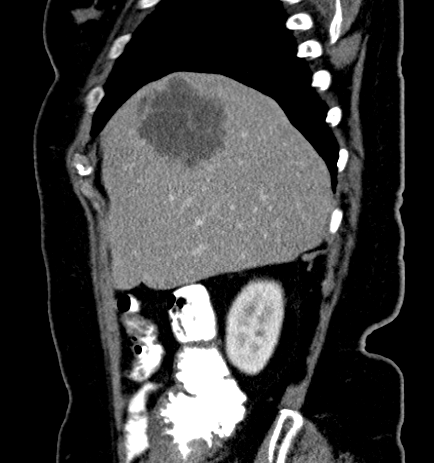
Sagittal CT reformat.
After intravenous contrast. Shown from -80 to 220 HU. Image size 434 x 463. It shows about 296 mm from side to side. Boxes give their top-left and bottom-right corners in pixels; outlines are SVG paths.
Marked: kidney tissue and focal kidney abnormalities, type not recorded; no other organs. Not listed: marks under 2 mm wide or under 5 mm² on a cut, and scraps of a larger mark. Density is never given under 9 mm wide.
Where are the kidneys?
Right kidney tissue: outline M257 280H268L279 284L283 291V321L279 339L266 365L259 372L248 374L240 371L235 367L230 361L227 354V314L233 301L240 291L248 283Z.
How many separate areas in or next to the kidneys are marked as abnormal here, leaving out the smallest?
One.
- Right renal focal lesion, at x1=254 y1=330 x2=263 y2=337; smaller than 5 mm in this plane.